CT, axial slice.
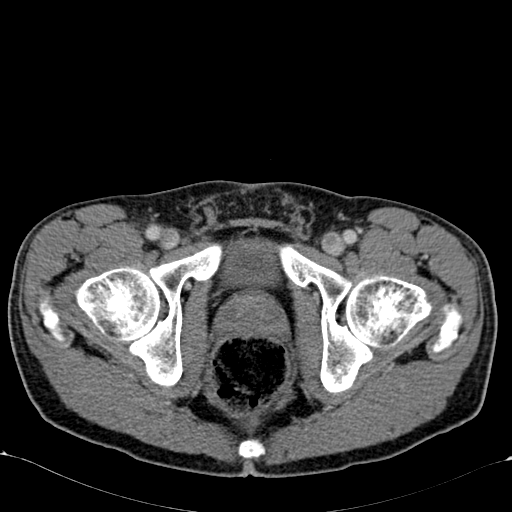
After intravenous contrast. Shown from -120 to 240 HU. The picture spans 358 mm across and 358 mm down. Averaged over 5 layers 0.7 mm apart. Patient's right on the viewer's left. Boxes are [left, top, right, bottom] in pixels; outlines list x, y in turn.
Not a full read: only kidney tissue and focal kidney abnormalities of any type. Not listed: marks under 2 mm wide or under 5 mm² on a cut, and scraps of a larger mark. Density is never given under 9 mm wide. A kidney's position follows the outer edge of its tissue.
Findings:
This slice is roughly 18 cm below the level of the kidney and shows no kidney.